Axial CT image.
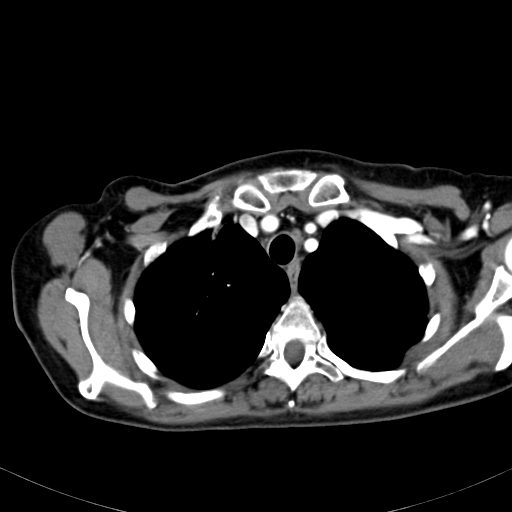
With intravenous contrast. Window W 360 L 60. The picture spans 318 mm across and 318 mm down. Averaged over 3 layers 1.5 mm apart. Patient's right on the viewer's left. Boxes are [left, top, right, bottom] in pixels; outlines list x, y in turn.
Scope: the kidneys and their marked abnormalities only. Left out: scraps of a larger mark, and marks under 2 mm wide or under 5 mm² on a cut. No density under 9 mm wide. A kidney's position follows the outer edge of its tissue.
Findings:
The slice lies above the level of the kidneys, by roughly 21 cm; no kidney tissue is cut.